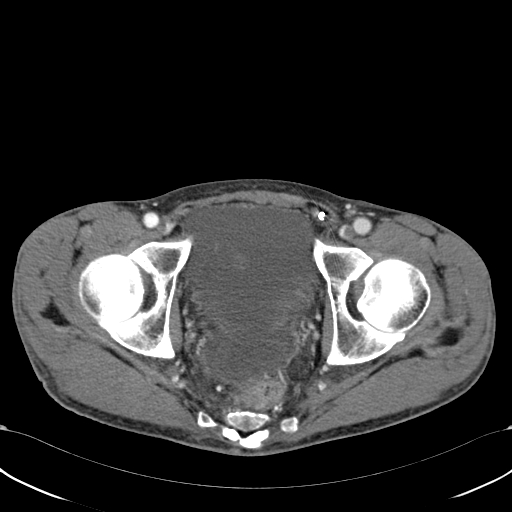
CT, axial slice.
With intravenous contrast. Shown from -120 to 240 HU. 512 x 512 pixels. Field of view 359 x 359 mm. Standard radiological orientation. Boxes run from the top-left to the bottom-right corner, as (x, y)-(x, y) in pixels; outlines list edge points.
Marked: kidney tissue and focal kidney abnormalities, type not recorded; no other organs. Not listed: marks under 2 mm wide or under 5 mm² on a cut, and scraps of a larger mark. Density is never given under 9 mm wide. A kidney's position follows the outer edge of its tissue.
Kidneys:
No kidney is on this slice, which lies about 14 cm below the level of the kidney.